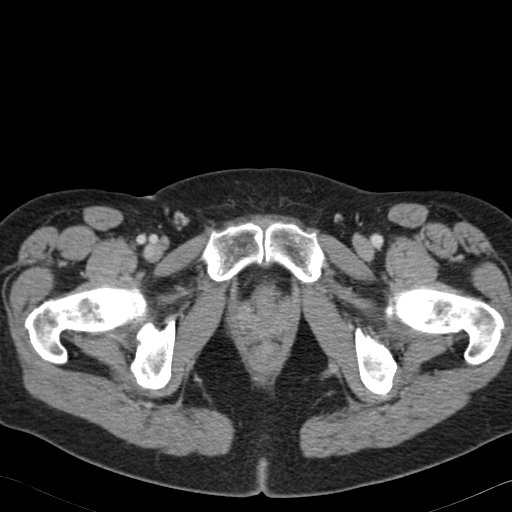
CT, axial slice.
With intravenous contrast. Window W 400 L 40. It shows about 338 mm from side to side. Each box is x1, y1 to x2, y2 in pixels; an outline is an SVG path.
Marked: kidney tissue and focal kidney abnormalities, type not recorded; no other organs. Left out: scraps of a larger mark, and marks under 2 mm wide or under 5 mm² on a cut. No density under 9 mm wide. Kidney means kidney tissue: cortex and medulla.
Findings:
No kidney is on this slice, which lies about 18 cm below the level of the kidneys.